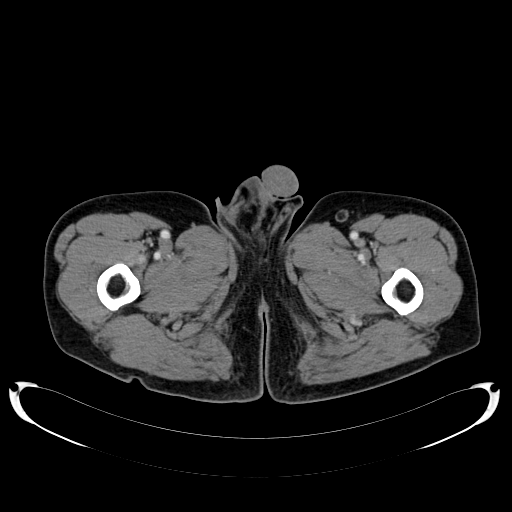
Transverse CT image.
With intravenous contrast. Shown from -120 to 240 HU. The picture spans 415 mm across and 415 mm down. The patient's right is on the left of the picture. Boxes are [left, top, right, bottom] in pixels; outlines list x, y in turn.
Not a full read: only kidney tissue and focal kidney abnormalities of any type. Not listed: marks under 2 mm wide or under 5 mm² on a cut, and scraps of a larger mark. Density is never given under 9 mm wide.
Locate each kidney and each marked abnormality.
The slice lies below the level of the kidneys, by roughly 27 cm; no kidney tissue is cut.